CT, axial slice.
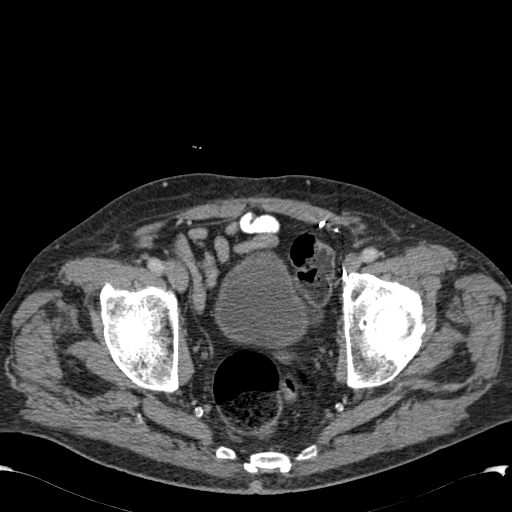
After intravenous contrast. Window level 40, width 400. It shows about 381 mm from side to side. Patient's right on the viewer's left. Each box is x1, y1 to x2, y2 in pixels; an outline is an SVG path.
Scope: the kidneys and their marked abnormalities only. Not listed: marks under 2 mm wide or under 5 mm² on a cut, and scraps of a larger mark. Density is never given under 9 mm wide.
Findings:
No kidney is on this slice, which lies about 16 cm below the level of the kidneys.